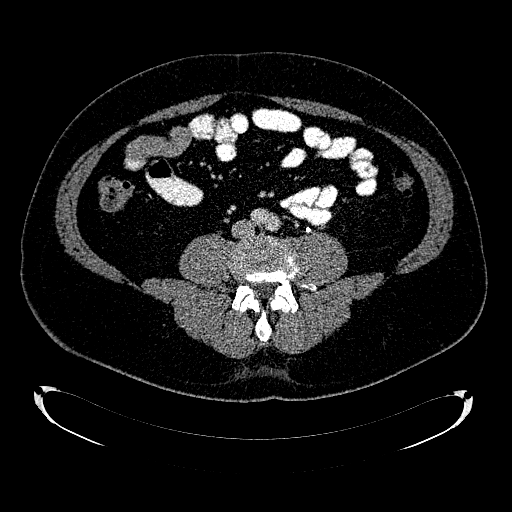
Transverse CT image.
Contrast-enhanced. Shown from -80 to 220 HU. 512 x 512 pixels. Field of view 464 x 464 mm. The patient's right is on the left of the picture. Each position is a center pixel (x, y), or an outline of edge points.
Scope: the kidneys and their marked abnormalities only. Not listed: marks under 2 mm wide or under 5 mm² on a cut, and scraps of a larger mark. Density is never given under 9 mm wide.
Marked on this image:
The slice lies below the level of the kidneys, by less than 3 cm; no kidney tissue is cut.